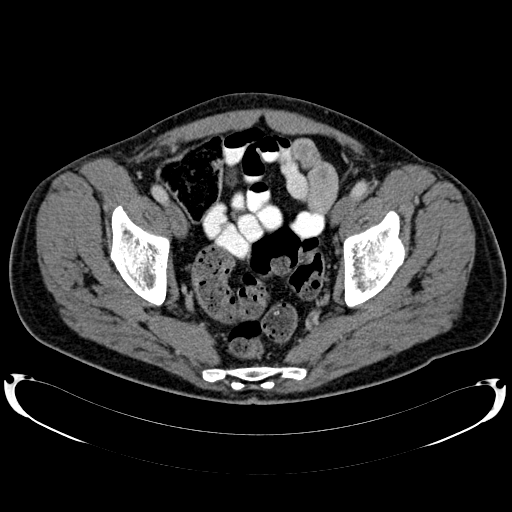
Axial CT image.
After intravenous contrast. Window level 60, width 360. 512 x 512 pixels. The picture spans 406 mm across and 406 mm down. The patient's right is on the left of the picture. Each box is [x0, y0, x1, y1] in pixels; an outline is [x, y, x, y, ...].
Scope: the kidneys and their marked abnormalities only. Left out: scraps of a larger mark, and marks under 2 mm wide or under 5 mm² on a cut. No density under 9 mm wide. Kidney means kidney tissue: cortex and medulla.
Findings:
The slice lies below the level of the kidneys, by roughly 14 cm; no kidney tissue is cut.